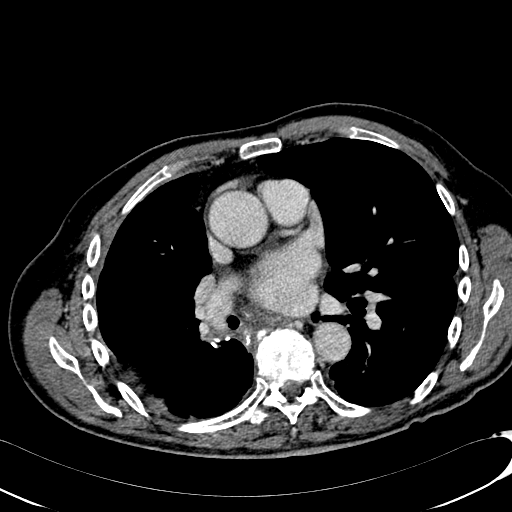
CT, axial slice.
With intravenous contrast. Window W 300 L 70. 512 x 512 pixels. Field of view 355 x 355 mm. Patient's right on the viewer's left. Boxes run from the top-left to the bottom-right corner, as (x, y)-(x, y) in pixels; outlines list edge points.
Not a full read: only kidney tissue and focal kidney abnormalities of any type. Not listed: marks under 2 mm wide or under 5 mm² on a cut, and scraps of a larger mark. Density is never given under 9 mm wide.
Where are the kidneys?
No kidney is on this slice, which lies roughly 12 cm above the level of the kidneys.
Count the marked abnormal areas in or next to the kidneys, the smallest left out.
None.